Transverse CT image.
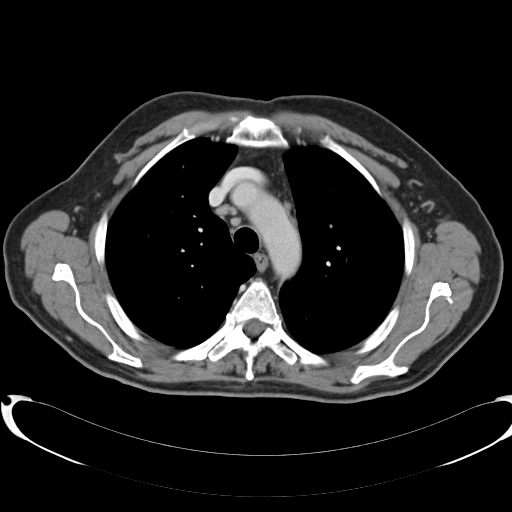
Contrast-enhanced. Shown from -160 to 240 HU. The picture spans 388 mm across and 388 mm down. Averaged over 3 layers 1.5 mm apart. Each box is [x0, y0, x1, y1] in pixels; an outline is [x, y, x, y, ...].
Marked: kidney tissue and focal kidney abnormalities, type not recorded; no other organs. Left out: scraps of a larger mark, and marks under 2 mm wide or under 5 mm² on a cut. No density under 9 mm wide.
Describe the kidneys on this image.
No kidney is on this slice, which lies roughly 23 cm above the level of the kidneys.